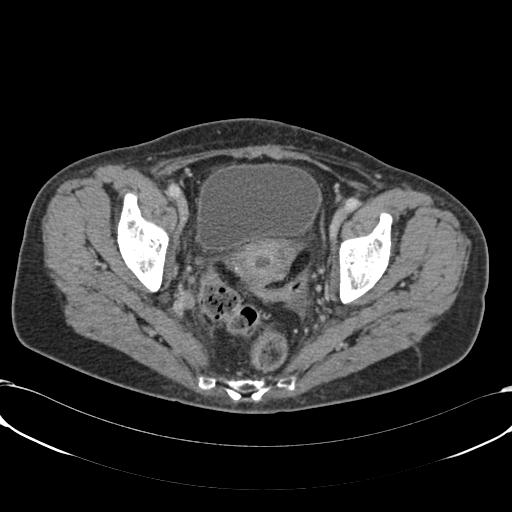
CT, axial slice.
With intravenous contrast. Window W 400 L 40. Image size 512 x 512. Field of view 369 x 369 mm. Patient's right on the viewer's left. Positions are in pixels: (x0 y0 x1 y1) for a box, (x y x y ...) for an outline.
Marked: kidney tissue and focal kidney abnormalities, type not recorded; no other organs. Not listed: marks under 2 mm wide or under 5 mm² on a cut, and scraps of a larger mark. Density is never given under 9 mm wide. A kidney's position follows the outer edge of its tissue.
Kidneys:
The slice lies below the level of the kidneys, by about 13 cm; no kidney tissue is cut.